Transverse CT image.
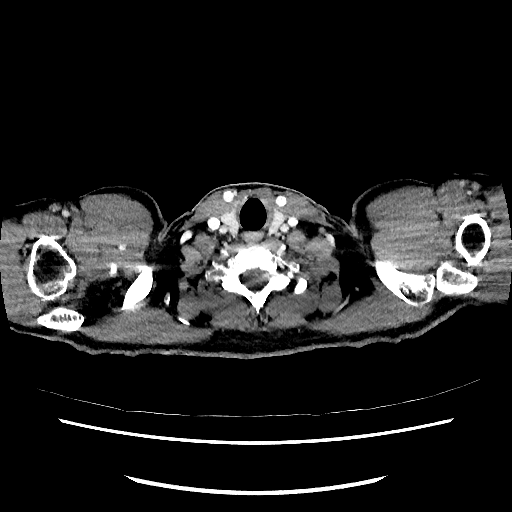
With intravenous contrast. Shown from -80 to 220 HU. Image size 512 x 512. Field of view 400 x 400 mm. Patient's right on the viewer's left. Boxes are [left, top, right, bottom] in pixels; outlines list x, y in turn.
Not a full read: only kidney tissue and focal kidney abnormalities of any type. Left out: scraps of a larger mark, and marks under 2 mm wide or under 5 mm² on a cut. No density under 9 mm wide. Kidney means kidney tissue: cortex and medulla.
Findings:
This slice is roughly 30 cm above the level of the kidneys and shows no kidney.